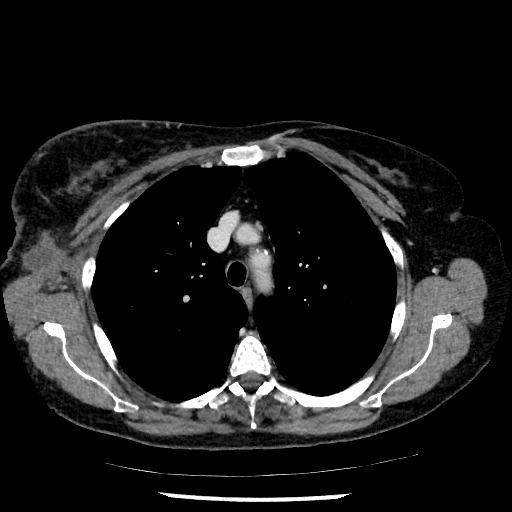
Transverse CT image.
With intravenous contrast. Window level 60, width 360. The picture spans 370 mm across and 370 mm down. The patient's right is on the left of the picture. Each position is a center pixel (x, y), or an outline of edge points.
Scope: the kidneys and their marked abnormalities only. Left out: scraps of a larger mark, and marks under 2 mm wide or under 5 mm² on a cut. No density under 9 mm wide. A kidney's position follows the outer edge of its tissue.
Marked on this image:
The slice lies above the level of the kidneys, by roughly 20 cm; no kidney tissue is cut.